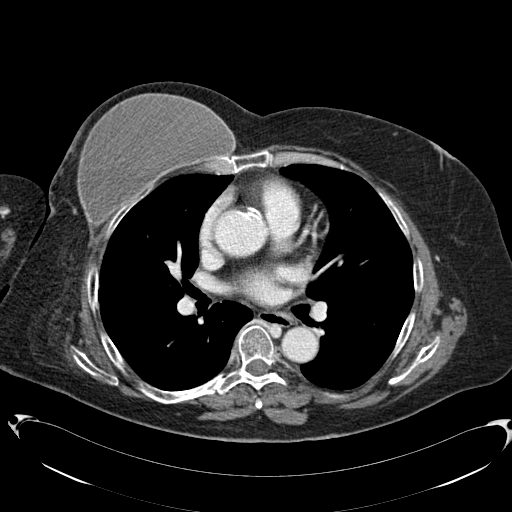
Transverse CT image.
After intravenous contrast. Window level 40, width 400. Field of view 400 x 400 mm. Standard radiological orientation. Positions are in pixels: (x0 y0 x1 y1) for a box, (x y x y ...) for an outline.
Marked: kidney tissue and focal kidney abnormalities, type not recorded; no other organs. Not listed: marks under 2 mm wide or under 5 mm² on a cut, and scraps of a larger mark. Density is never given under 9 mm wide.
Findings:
The slice lies above the level of the kidneys, by roughly 14 cm; no kidney tissue is cut.